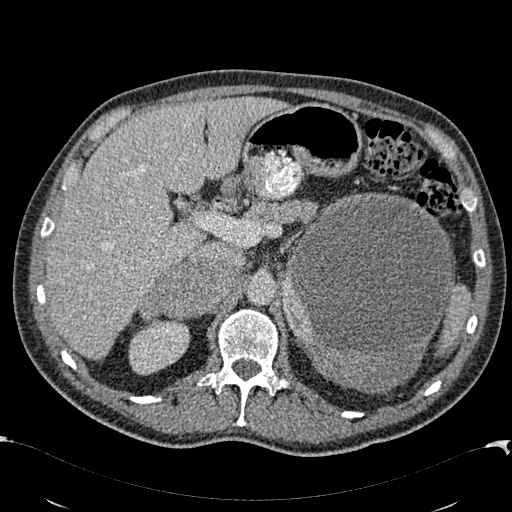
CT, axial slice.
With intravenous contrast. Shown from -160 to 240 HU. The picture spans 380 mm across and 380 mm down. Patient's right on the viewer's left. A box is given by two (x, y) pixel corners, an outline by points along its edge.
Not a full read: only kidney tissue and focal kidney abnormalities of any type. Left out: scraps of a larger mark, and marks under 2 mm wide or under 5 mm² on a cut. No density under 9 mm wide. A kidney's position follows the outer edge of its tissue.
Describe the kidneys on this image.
Right kidney tissue: (128, 321)-(192, 377); the slice crosses its upper pole. Left kidney tissue: outline (290, 272) (292, 282) (309, 322) (312, 334) (316, 342) (328, 352) (337, 354) (355, 354) (378, 351) (386, 352) (402, 349) (420, 342) (435, 329) (427, 352) (414, 367) (409, 376) (402, 384) (390, 393) (366, 394) (342, 387) (332, 382) (317, 368) (304, 351) (295, 331) (290, 325) (287, 314) (286, 316) (284, 286) (286, 282) (286, 276) (288, 276).
The left kidney has a focal abnormality of 127 x 120 mm, outline (356, 196) (391, 196) (406, 200) (424, 211) (438, 224) (448, 243) (452, 260) (452, 273) (443, 308) (438, 322) (432, 332) (424, 340) (415, 345) (387, 352) (379, 351) (356, 354) (336, 354) (329, 353) (322, 349) (316, 343) (312, 335) (309, 323) (291, 280) (291, 268) (298, 244) (303, 234) (313, 221) (324, 210) (348, 197); average density 15 HU, hypodense to the adjacent parenchyma (55 HU).
No focal abnormality is marked in the right kidney on this image.